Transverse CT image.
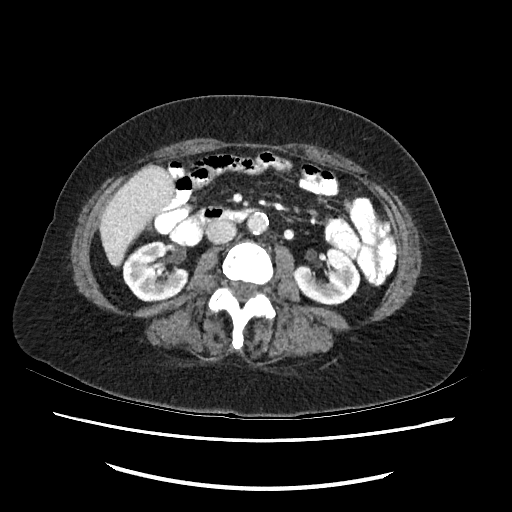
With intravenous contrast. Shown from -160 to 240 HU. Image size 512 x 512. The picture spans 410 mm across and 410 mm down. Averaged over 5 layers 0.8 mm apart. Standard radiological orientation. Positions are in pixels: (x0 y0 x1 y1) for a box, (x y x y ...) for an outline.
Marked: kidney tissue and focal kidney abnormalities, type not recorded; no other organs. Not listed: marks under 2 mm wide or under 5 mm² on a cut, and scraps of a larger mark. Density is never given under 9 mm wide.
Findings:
Right kidney tissue: outline (152 242 164 243 166 250 166 254 164 256 161 258 156 258 151 263 156 275 159 279 166 279 173 269 183 269 189 275 186 284 182 289 172 297 159 301 142 301 125 284 123 277 123 268 126 261 134 252 142 246), at the level of its mid portion. Left kidney tissue: outline (330 250 338 250 351 260 360 274 360 282 354 294 349 299 344 301 344 303 327 305 309 298 302 292 295 278 295 270 299 267 309 267 314 278 317 280 321 280 324 283 328 282 334 271 334 268 327 257 327 253).
No focal abnormality is marked in the left kidney on this image.